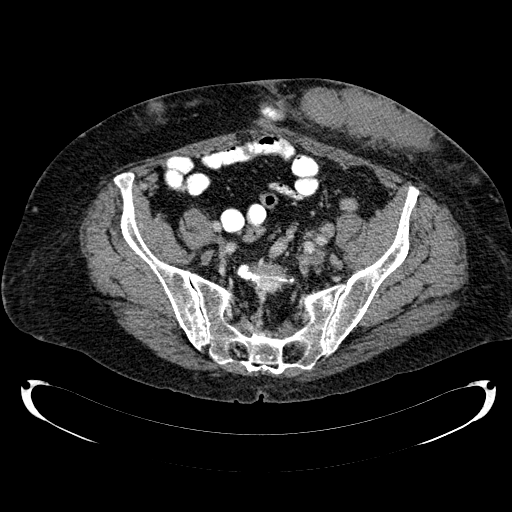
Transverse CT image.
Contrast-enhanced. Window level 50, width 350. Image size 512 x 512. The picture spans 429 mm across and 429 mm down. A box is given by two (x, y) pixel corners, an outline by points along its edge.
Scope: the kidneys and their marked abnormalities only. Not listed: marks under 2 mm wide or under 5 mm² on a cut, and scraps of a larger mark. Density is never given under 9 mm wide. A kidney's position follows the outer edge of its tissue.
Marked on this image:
This slice is about 10 cm below the level of the kidney and shows no kidney.